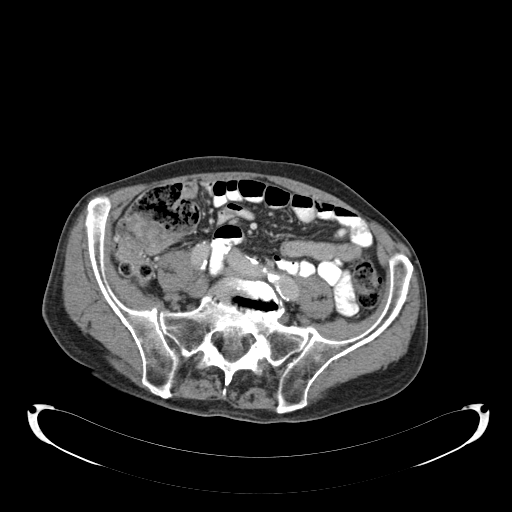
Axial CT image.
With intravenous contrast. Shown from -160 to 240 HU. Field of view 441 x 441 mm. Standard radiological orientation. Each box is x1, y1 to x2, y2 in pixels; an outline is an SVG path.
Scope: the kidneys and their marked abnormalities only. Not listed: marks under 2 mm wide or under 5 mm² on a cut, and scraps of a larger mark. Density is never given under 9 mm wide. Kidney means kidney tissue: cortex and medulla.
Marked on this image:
The slice lies below the level of the kidneys, by less than 3 cm; no kidney tissue is cut.